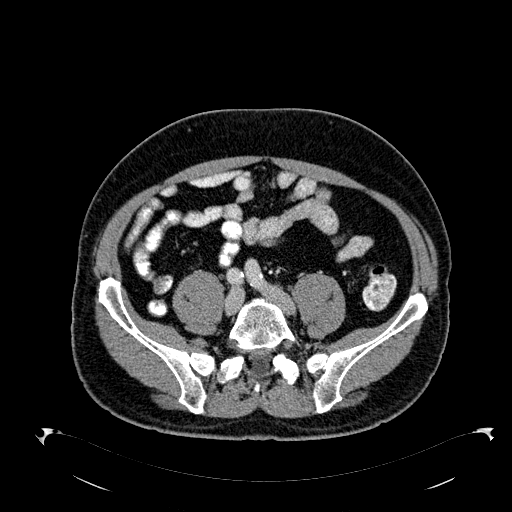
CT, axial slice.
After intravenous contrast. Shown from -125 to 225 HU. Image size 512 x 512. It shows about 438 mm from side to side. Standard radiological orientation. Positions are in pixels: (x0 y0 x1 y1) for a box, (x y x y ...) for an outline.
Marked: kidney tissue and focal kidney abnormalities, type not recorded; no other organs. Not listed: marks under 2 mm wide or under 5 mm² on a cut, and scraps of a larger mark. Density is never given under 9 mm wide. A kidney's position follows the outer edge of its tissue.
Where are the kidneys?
This slice is roughly 5 cm below the level of the kidneys and shows no kidney.
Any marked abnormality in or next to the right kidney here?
No.
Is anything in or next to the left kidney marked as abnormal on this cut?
No.